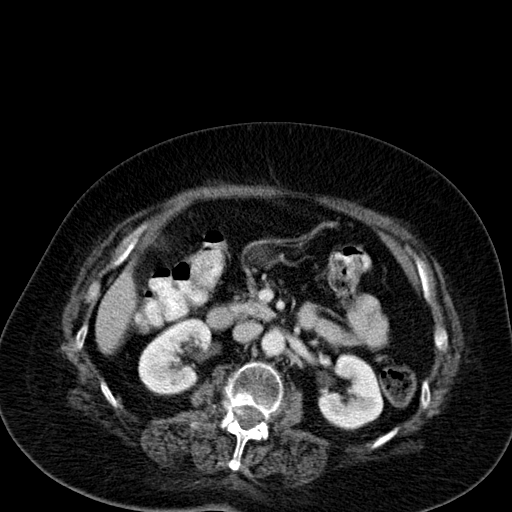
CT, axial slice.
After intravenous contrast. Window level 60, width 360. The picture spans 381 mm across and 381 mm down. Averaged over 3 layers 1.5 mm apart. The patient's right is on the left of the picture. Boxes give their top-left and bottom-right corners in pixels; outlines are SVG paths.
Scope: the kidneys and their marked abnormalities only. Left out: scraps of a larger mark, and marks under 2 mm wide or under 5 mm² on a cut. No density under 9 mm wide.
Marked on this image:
Right kidney tissue: x1=137 y1=318 x2=212 y2=397, at the level of its interpolar region. The left renal parenchyma is at x1=316 y1=353 x2=385 y2=432, at the level of its interpolar region.
No focal lesion is recorded in either kidney on this cut.